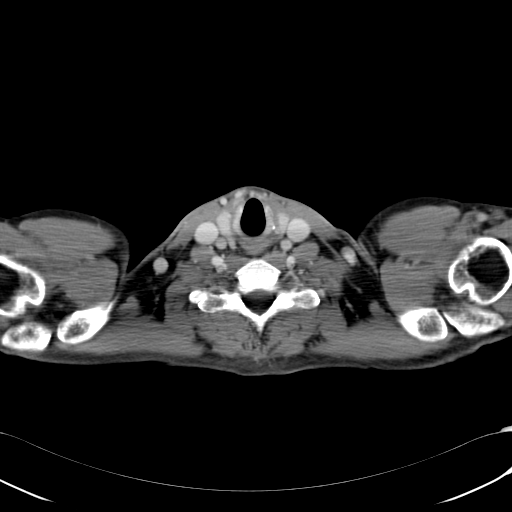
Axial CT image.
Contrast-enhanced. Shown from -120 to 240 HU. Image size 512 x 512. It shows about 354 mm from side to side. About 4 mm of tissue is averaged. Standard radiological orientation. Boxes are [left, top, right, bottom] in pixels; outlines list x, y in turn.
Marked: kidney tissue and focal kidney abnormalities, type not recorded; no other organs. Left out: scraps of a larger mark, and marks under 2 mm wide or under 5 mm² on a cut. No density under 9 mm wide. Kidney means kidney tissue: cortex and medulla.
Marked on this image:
This slice is roughly 32 cm above the level of the kidneys and shows no kidney.